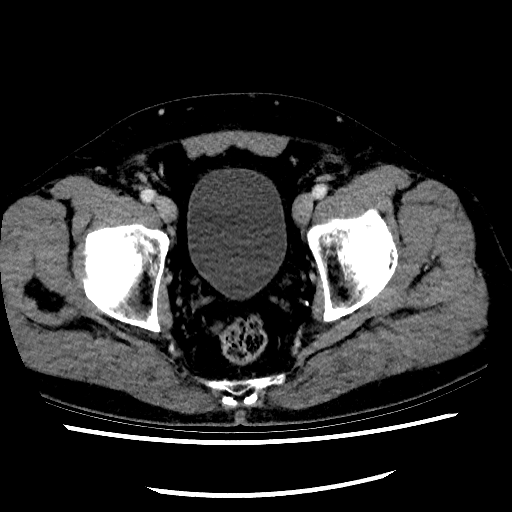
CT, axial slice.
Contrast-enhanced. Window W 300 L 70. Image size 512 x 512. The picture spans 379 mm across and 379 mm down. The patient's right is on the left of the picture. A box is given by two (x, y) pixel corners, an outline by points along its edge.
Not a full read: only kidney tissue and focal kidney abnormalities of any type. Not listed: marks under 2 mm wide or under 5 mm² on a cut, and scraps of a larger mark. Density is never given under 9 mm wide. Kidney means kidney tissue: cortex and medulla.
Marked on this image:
No kidney is on this slice, which lies about 16 cm below the level of the kidneys.